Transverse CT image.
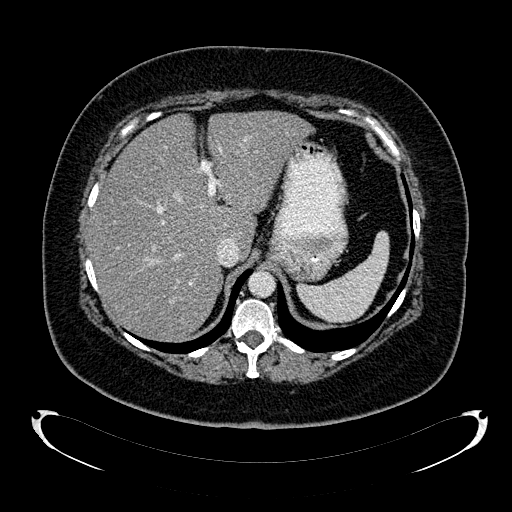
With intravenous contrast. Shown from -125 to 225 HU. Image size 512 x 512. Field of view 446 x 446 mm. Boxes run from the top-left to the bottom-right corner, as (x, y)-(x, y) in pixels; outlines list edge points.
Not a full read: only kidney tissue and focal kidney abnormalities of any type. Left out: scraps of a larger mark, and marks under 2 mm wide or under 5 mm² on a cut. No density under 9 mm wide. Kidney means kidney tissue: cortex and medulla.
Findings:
The slice lies above the level of the kidneys, by roughly 3 cm; no kidney tissue is cut.